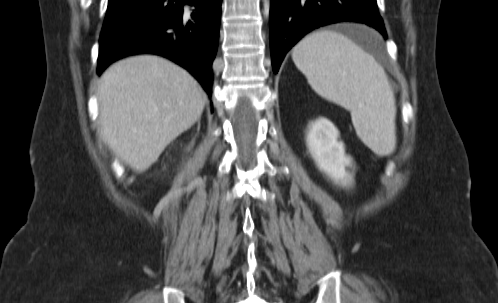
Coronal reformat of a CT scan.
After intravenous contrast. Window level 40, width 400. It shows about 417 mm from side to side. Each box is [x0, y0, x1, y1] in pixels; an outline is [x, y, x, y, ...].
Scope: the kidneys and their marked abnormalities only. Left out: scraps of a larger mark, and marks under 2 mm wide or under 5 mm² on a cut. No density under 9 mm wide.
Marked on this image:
The right kidney is not seen on this cut. Left kidney tissue: outline [320, 117, 330, 120, 335, 126, 339, 134, 339, 140, 344, 145, 345, 152, 352, 161, 352, 166, 350, 168, 352, 179, 349, 185, 342, 185, 336, 181, 333, 181, 319, 168, 309, 152, 307, 145, 307, 130, 309, 124].
No focal abnormality is marked in the left kidney on this image.